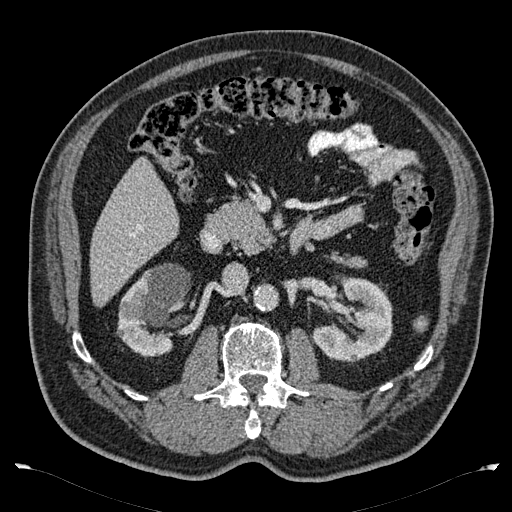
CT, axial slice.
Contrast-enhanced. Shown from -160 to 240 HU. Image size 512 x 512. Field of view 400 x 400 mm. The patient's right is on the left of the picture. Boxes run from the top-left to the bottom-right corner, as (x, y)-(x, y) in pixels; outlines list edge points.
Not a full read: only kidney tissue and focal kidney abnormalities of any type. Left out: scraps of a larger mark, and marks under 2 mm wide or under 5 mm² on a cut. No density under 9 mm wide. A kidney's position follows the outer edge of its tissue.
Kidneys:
Right kidney tissue: outline (145, 270) (149, 270) (147, 276) (147, 294) (142, 299) (143, 321) (139, 324) (139, 327) (142, 329) (146, 329) (151, 334) (164, 334) (166, 337) (170, 339) (170, 341) (172, 342) (172, 349) (168, 353) (165, 353) (164, 355) (159, 355) (157, 352) (156, 352) (154, 356) (141, 355) (140, 353) (134, 351) (129, 347) (127, 343) (128, 340) (127, 338) (125, 340) (122, 339) (125, 334) (124, 331) (121, 329) (117, 329) (119, 323) (120, 302) (122, 301) (125, 293) (132, 287) (132, 285) (137, 280) (140, 279) (141, 275), at the level of its middle third. Left kidney tissue: outline (344, 277) (366, 279) (378, 285) (381, 290) (385, 293) (385, 295) (388, 297) (390, 304) (392, 305) (393, 332) (390, 336) (388, 343) (381, 351) (372, 353) (371, 355) (362, 358) (361, 360) (357, 360) (357, 356) (355, 354) (351, 355) (353, 361) (342, 361) (337, 360) (336, 358) (329, 357) (322, 349) (317, 346) (314, 340) (315, 330) (317, 328) (320, 328) (321, 326) (332, 326) (333, 328) (335, 326) (336, 328) (346, 333) (347, 336) (353, 340) (355, 340) (358, 335) (364, 331) (357, 325) (356, 315) (363, 311) (366, 305) (364, 302) (361, 300) (348, 300) (346, 294) (344, 293) (341, 282) (344, 280); the slice crosses its middle third.
Focal abnormality of the right kidney, posterolateral part, 7 mm, at (115, 328)-(126, 338).
Focal abnormality of the right kidney, at (123, 337)-(129, 344); smaller than 5 mm in this plane.
Focal abnormality of the right kidney, anteromedial part, 52 mm, outline (164, 263) (172, 263) (183, 267) (186, 270) (189, 277) (189, 287) (183, 300) (175, 307) (169, 310) (170, 317) (166, 323) (161, 326) (151, 326) (145, 323) (142, 319) (142, 298) (147, 293) (147, 275) (149, 271) (155, 266); about 10 HU inside, close to water in density, darker than the nearby kidney tissue (about 75 HU).
Focal abnormality of the right kidney, at (153, 351)-(160, 358); under 5 mm on this cut.
Left renal focal abnormality, at (336, 272)-(346, 282); only its edge is cut here.
The left kidney has a focal abnormality of 6 mm, posterior part, at (350, 353)-(358, 361).